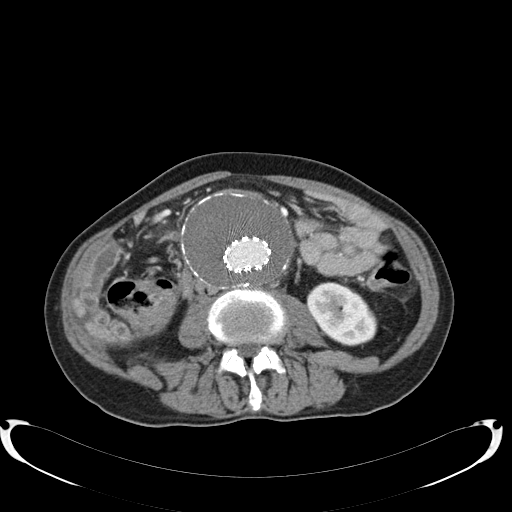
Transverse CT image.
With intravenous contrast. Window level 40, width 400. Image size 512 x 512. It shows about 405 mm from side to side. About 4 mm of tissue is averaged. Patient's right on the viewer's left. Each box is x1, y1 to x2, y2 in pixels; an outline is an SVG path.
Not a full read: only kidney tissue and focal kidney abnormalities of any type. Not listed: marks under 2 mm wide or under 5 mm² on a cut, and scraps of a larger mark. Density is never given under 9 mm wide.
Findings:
The right kidney is not seen on this cut. The left renal parenchyma is at x1=305 y1=281 x2=379 y2=347; the slice crosses its lower pole.
Abnormality of the left kidney, at x1=332 y1=299 x2=337 y2=305; only its edge is cut here.